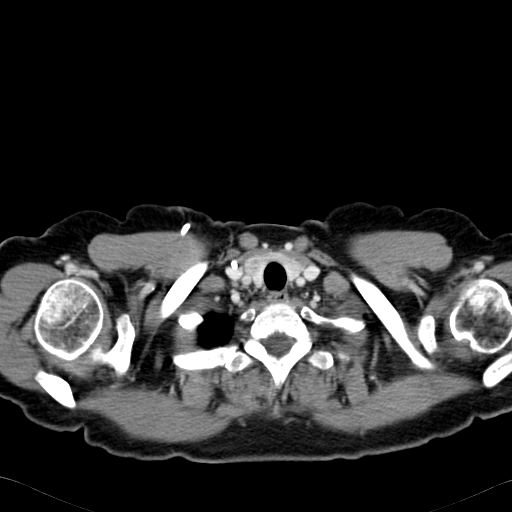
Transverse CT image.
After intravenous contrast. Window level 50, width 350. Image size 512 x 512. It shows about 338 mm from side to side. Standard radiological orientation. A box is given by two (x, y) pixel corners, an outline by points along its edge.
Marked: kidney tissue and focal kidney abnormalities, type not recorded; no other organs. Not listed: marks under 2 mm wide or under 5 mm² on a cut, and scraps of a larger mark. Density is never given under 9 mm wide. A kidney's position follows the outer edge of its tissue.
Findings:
This slice is about 23 cm above the level of the kidneys and shows no kidney.